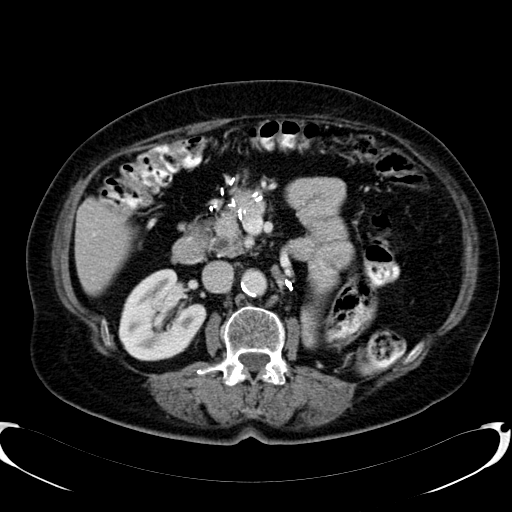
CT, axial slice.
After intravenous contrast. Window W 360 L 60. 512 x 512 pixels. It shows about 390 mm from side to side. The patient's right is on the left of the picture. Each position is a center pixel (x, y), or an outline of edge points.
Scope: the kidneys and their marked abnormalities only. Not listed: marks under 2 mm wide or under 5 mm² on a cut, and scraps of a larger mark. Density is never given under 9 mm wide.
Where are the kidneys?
Right kidney tissue: outline (160, 270) (172, 270) (176, 273) (177, 281) (175, 287) (167, 296) (163, 305) (156, 312) (155, 318) (152, 320) (154, 322) (152, 329) (156, 332) (166, 331) (172, 325) (173, 320) (177, 317) (177, 315) (182, 310) (187, 309) (189, 306) (192, 305) (203, 306) (203, 308) (206, 311) (206, 318) (203, 321) (201, 327) (198, 329) (196, 335) (193, 337) (188, 347) (184, 351) (176, 354) (175, 356) (169, 358) (161, 358) (160, 360) (140, 360) (139, 358) (131, 356) (126, 351) (125, 346) (122, 343) (121, 337) (119, 336) (119, 327) (121, 326) (123, 309) (125, 308) (127, 298) (130, 296) (130, 294) (133, 292) (133, 290) (137, 287) (140, 282) (145, 280) (151, 274) (159, 272); the slice crosses its middle third. There is no left kidney.
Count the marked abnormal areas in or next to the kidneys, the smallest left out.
None.
No focal abnormality is recorded in the right kidney on this cut.